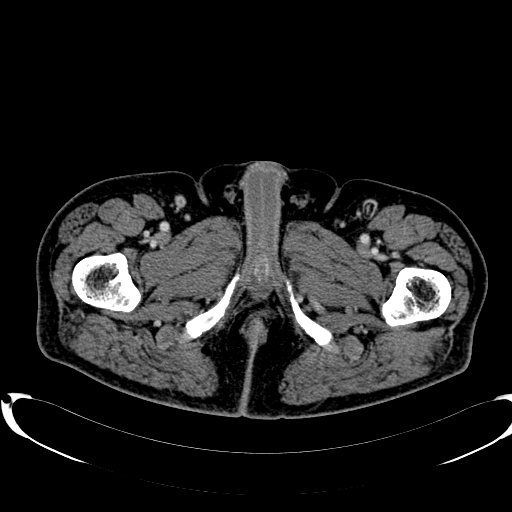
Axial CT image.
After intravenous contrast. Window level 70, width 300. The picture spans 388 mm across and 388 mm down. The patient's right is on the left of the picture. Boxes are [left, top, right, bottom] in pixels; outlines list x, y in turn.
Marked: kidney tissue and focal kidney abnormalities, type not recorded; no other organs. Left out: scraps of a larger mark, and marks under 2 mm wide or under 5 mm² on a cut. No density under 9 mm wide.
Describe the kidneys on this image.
The slice lies below the level of the kidneys, by roughly 22 cm; no kidney tissue is cut.